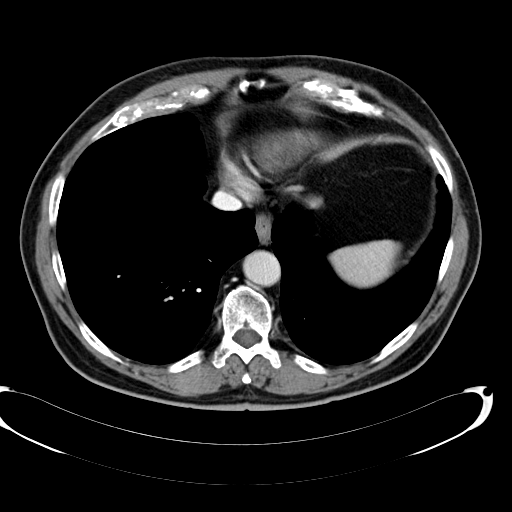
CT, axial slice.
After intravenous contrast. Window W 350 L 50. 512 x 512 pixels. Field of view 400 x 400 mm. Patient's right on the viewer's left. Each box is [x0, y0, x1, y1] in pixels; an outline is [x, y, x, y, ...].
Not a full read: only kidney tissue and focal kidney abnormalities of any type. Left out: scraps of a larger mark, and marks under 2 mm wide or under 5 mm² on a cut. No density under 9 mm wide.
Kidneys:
No kidney is on this slice, which lies about 7 cm above the level of the kidney.